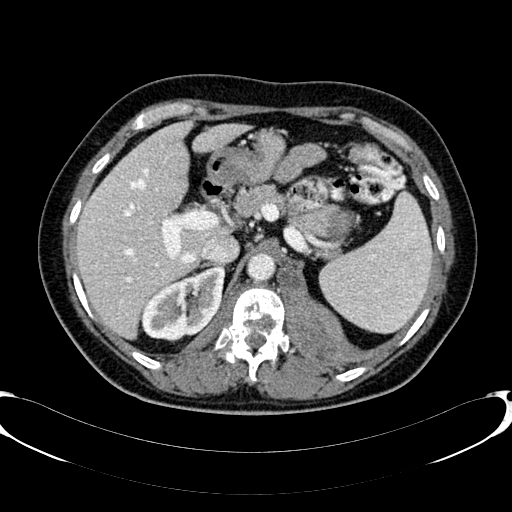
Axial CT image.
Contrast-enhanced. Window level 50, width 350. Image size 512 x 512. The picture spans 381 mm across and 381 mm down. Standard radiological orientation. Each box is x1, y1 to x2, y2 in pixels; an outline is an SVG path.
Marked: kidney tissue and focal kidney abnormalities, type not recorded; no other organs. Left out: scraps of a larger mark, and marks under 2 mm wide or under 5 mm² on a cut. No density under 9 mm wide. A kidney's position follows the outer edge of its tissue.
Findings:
Right kidney x1=141 y1=266 x2=226 y2=341. The left kidney is not seen on this cut.
No focal abnormality is marked in the right kidney on this image.